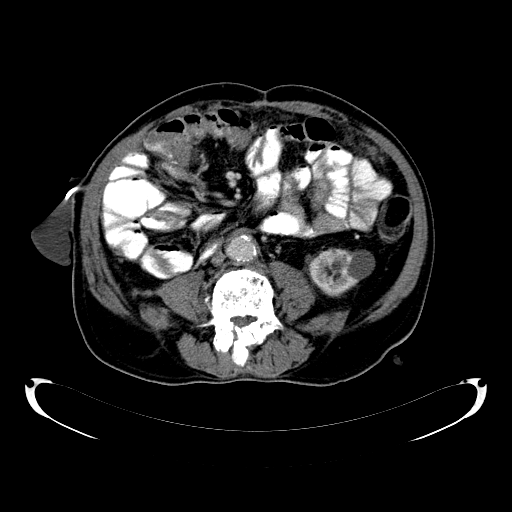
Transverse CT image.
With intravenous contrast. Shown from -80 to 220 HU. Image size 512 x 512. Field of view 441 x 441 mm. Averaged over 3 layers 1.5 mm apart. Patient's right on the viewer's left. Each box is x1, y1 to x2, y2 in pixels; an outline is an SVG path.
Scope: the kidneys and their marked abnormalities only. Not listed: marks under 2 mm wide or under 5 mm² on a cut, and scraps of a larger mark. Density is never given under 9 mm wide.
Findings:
No right kidney on this image. Left kidney tissue: outline M328 248H331V250L335 254L338 252V248L349 251L351 260L347 272L350 276L360 279L358 284L352 289L338 296L325 295L316 287L311 277V262L319 252Z, cut through its lower third.
The left kidney has a focal lesion of 16 x 8 mm, medial part, at x1=302 y1=254 x2=314 y2=275. Focal lesion of the left kidney, anterior part, 6 x 5 mm, at x1=330 y1=247 x2=339 y2=255. The left kidney has a focal lesion of 27 x 25 mm, lateral part, at x1=346 y1=249 x2=377 y2=280; about 15 HU inside, close to water in density, darker than the nearby kidney tissue (about 80 HU).